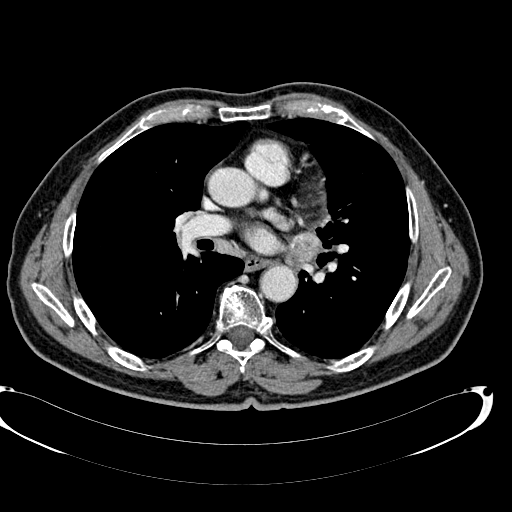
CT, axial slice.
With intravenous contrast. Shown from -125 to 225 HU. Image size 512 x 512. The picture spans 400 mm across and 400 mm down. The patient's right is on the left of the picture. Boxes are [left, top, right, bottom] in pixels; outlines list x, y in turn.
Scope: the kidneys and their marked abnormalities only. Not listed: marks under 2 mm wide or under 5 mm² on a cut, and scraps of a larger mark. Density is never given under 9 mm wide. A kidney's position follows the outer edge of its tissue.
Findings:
No kidney is on this slice, which lies about 15 cm above the level of the kidney.